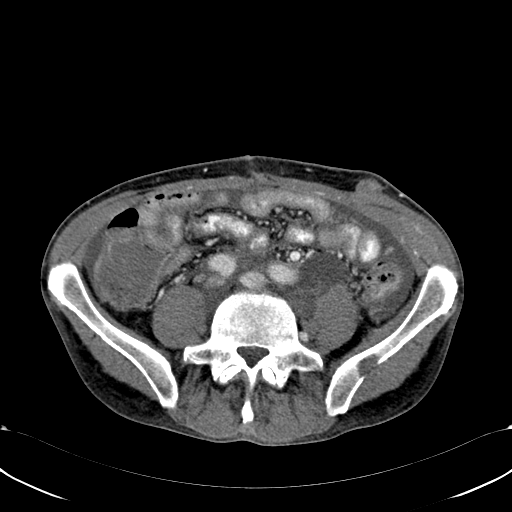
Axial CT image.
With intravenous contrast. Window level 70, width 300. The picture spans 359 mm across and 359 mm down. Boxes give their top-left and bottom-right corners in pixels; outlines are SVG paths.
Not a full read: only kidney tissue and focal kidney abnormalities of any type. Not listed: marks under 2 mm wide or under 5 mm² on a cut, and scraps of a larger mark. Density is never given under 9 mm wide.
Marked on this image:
This slice is less than 3 cm below the level of the kidney and shows no kidney.